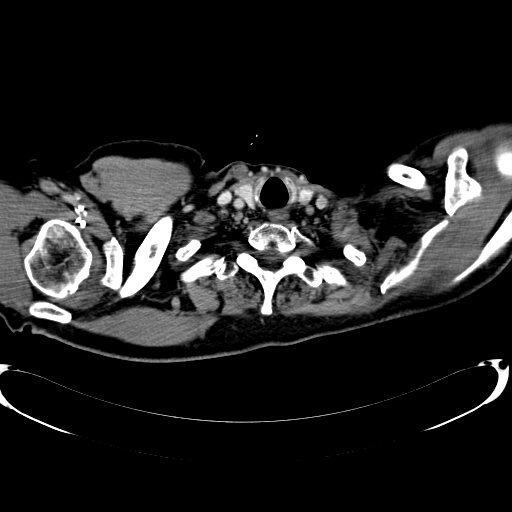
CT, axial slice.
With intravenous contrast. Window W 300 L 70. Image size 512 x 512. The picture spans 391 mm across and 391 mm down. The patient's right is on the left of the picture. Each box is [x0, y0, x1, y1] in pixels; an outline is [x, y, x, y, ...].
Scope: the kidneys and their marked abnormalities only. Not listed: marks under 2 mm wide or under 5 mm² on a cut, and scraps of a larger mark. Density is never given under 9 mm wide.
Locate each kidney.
This slice is about 30 cm above the level of the kidneys and shows no kidney.
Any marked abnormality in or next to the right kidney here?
No.
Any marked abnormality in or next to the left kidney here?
No.